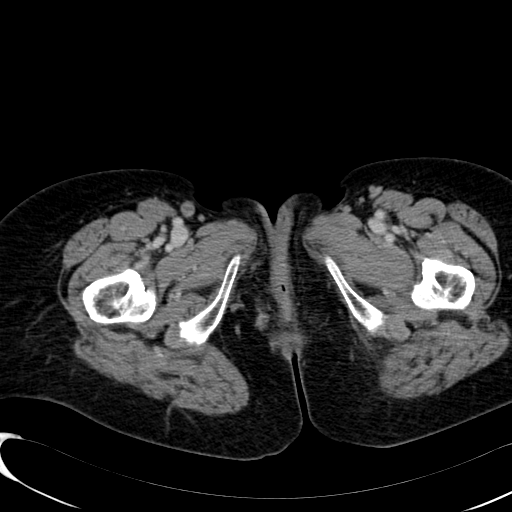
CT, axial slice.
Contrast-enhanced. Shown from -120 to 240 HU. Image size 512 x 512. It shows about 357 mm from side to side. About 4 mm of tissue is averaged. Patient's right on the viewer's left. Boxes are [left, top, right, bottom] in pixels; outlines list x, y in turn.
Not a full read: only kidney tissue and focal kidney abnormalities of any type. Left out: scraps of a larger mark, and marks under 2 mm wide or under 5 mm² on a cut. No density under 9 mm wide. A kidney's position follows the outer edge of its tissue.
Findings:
The slice lies below the level of the kidneys, by about 22 cm; no kidney tissue is cut.